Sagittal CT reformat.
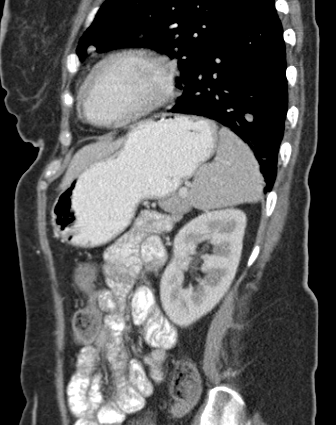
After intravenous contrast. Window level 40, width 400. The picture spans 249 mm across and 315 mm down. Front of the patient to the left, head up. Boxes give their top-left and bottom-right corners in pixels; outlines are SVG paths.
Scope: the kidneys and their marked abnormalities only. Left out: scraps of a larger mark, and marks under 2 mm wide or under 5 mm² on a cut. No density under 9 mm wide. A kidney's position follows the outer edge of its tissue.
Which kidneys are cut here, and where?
Left kidney tissue: x1=158 y1=207 x2=248 y2=329.
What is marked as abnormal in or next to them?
The left kidney shows no marked focal abnormality here.